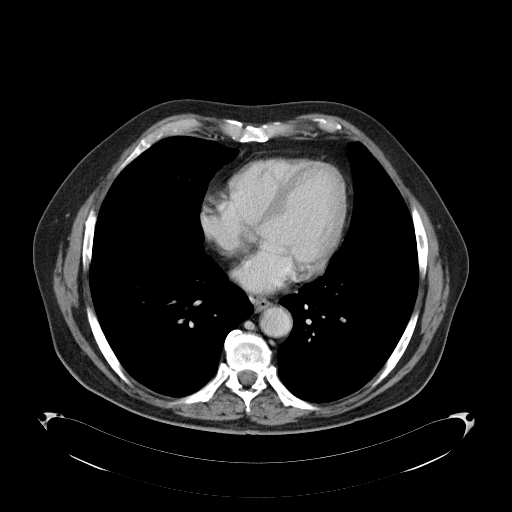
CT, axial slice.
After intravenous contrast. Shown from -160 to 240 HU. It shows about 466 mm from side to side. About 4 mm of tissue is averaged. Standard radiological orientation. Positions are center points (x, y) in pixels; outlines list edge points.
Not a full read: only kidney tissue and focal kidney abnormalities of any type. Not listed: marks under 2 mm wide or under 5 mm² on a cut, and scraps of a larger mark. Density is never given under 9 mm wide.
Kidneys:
No kidney is on this slice, which lies about 13 cm above the level of the kidneys.